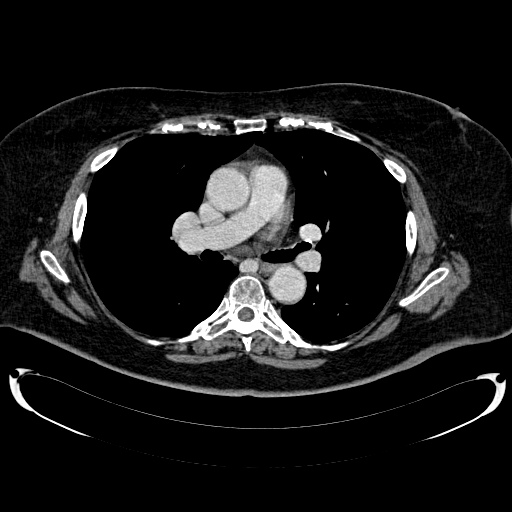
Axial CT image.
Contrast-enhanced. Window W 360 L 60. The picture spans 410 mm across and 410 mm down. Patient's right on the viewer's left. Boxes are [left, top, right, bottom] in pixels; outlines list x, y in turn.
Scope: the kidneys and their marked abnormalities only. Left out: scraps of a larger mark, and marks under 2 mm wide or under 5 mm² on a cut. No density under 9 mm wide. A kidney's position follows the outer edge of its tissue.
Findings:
This slice is roughly 20 cm above the level of the kidney and shows no kidney.